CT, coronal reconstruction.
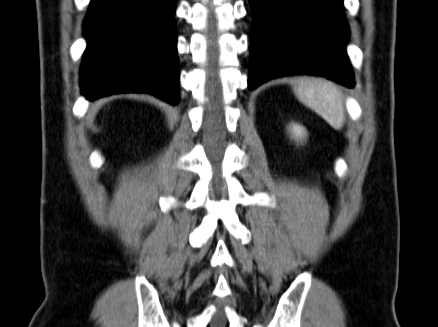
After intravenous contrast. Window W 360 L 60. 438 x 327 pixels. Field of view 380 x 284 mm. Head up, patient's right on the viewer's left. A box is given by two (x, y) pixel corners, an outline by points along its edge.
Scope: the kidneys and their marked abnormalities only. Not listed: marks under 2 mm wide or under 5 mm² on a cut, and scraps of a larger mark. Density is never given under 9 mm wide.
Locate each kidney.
No right kidney on this image. The left renal parenchyma is at (287, 122)-(309, 142).
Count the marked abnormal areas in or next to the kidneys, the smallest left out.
None.
No focal abnormality is recorded in the left kidney on this cut.